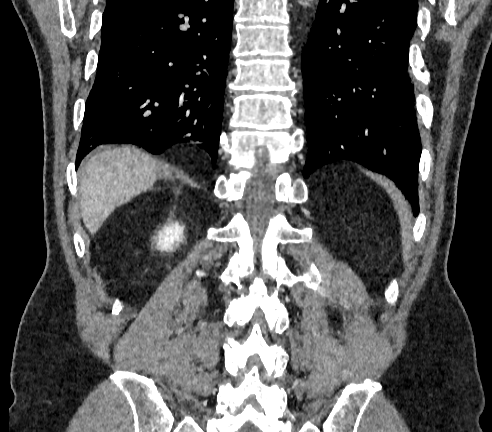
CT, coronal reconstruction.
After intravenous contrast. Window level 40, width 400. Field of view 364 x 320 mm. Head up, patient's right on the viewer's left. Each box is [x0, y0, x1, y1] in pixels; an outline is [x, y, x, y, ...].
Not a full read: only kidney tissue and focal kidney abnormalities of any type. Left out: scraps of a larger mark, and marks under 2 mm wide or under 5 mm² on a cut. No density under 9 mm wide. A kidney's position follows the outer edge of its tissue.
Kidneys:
Right kidney tissue: outline [171, 222, 179, 224, 183, 230, 183, 235, 181, 241, 174, 249, 169, 252, 162, 252, 158, 247, 158, 242, 157, 241, 158, 234, 162, 229, 164, 229]. The left kidney is not seen on this cut.
No focal abnormality is recorded in the right kidney on this cut.